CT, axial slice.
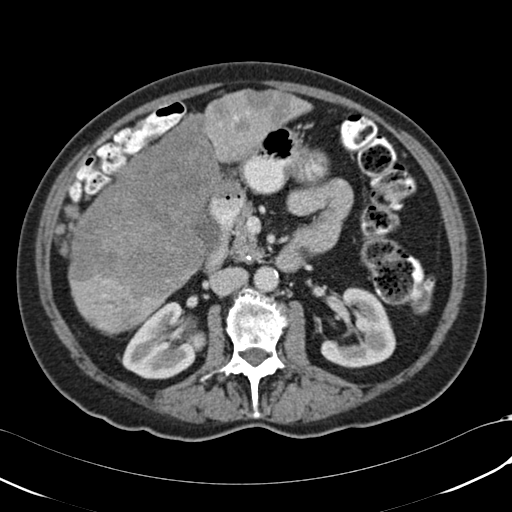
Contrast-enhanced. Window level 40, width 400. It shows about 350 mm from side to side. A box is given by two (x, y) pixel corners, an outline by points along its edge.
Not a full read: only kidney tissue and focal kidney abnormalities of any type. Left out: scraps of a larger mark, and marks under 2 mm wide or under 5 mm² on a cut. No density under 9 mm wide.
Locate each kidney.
Right kidney tissue: outline (171, 303) (178, 303) (181, 307) (181, 316) (172, 323) (165, 334) (164, 339) (168, 343) (177, 347) (190, 341) (194, 336) (201, 335) (204, 339) (204, 346) (195, 353) (194, 362) (188, 368) (181, 372) (167, 378) (142, 377) (127, 369) (123, 365) (124, 351) (136, 332) (145, 322) (151, 318) (159, 309), at the level of its mid portion. Left kidney tissue: outline (351, 288) (366, 290) (372, 293) (378, 299) (379, 303) (383, 307) (384, 311) (390, 320) (392, 333) (395, 335) (396, 349) (393, 353) (387, 359) (378, 362) (372, 366) (341, 365) (332, 362) (322, 355) (321, 346) (324, 340) (333, 340) (336, 343) (336, 345) (340, 347) (357, 345) (366, 338) (363, 333) (358, 329) (358, 326) (356, 324) (358, 317) (357, 310) (350, 307) (344, 300) (345, 291); the slice crosses its mid portion.
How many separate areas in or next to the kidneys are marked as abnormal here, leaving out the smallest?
None.
No focal lesion is recorded in either kidney on this cut.